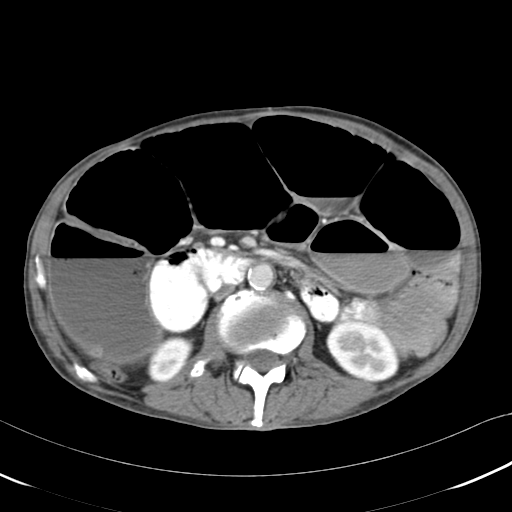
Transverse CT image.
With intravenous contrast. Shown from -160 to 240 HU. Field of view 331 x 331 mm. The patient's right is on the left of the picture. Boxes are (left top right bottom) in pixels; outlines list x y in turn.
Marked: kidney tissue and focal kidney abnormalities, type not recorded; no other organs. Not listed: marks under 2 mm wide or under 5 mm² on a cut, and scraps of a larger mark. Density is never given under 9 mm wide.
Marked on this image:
The right renal parenchyma is at (150 339 192 382), at the level of its lower pole. Left kidney tissue: (326 321 399 383), cut through its lower pole.
No focal lesion is recorded in either kidney on this cut.